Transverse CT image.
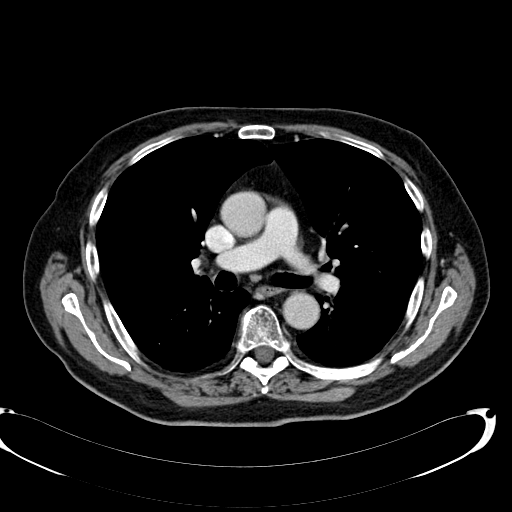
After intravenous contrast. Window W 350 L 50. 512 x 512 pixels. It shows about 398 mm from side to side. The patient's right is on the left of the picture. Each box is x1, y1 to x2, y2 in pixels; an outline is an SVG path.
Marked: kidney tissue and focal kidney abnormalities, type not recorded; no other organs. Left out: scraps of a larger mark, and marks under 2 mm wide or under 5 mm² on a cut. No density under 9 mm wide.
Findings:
No kidney is on this slice, which lies about 15 cm above the level of the kidneys.